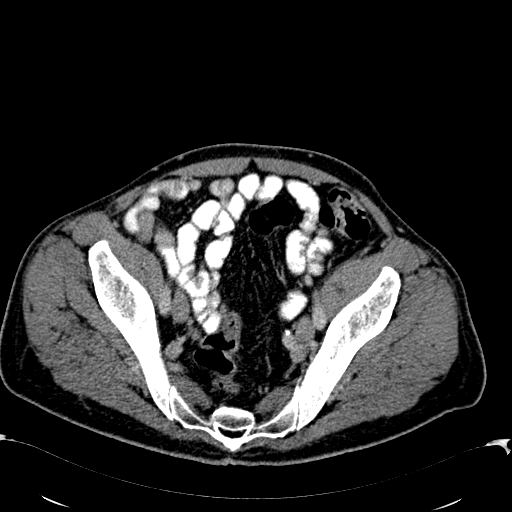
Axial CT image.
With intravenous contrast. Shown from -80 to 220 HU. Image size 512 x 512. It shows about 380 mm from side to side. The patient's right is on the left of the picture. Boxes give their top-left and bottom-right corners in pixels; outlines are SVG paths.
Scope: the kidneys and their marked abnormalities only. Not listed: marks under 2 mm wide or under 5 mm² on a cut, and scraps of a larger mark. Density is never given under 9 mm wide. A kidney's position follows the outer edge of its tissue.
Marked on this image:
This slice is about 5 cm below the level of the kidneys and shows no kidney.